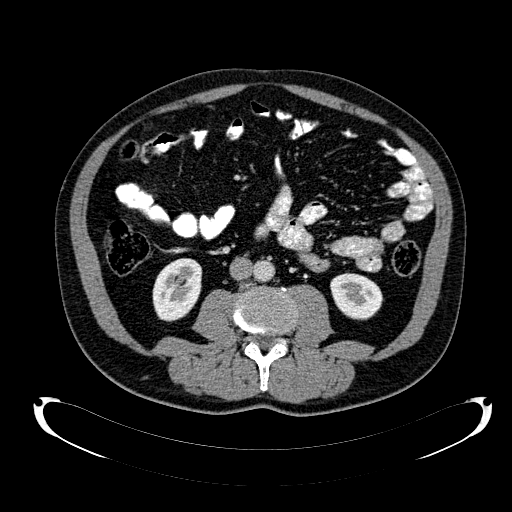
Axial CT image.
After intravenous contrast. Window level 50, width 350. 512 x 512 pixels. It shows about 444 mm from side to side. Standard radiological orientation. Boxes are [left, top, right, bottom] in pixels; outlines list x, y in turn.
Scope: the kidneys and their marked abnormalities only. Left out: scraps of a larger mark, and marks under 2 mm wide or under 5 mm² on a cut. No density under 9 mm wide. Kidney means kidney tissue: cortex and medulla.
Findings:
Right kidney tissue: outline [179, 258, 189, 258, 196, 261, 200, 265, 202, 269, 200, 293, 194, 307, 188, 313, 177, 320, 165, 321, 157, 316, 154, 308, 154, 286, 161, 271, 168, 264]; the slice crosses its lower pole. Left kidney tissue: outline [341, 274, 357, 274, 368, 278, 377, 285, 384, 298, 380, 310, 376, 314, 368, 319, 356, 320, 346, 316, 338, 309, 335, 304, 330, 289, 330, 284, 336, 276], at the level of its lower pole.
No focal abnormality is marked in either kidney on this image.